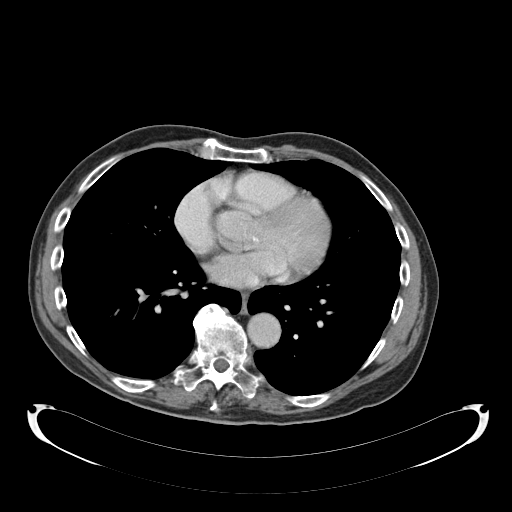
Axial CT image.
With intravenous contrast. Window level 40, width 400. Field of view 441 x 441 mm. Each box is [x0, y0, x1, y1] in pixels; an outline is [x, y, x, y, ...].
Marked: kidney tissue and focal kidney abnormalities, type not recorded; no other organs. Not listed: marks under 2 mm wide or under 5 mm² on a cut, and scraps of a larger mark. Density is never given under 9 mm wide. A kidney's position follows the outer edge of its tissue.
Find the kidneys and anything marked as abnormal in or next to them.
No kidney is on this slice, which lies about 9 cm above the level of the kidneys.